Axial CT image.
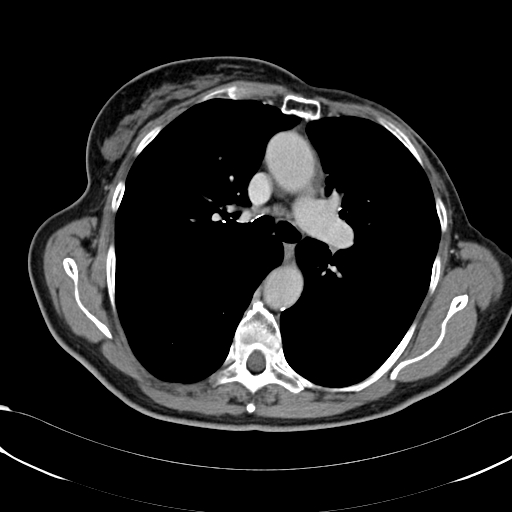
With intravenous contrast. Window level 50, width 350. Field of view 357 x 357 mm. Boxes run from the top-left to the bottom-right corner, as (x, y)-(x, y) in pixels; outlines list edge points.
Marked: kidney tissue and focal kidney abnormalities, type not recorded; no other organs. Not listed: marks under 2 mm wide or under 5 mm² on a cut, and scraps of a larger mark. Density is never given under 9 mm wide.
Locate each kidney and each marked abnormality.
This slice is about 19 cm above the level of the kidneys and shows no kidney.